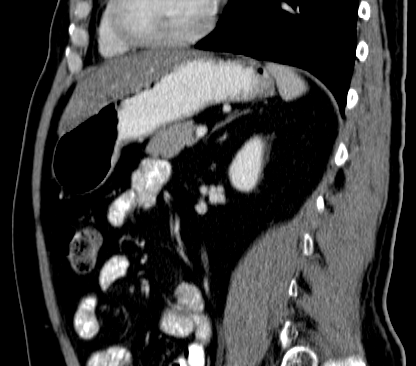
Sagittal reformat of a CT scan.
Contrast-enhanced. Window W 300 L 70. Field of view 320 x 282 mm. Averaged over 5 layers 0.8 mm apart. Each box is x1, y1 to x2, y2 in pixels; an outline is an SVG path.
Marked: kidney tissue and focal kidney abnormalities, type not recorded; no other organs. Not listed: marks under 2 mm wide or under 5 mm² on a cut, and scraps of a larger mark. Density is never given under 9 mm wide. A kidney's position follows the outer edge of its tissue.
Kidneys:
Left kidney x1=227 y1=135 x2=267 y2=194.
No focal lesion is recorded in the left kidney on this cut.